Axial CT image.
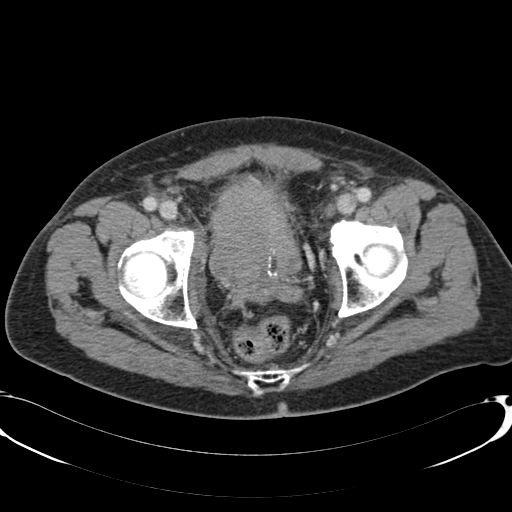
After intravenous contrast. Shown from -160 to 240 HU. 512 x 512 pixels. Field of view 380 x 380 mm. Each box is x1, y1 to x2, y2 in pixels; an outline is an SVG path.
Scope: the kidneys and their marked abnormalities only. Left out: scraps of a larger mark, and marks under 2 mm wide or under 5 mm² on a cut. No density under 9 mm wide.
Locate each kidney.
This slice is about 16 cm below the level of the kidneys and shows no kidney.
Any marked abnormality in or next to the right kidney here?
No.
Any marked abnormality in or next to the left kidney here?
No.